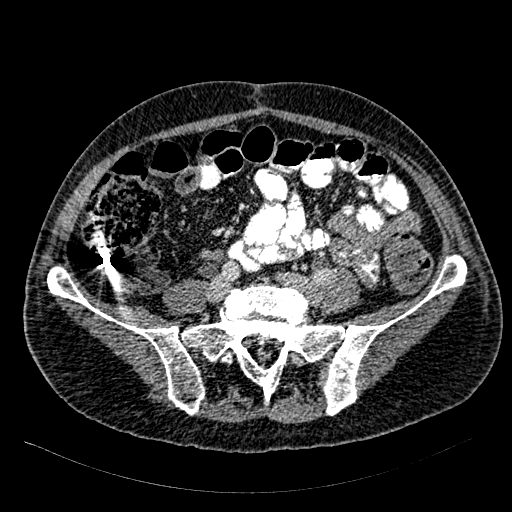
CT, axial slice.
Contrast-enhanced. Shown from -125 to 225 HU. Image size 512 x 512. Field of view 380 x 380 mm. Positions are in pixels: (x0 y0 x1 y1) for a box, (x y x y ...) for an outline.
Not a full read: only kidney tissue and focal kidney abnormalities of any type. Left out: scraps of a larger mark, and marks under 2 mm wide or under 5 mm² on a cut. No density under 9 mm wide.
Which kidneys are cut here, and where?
The slice lies below the level of the kidneys, by about 4 cm; no kidney tissue is cut.
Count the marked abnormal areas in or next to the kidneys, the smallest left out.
None.